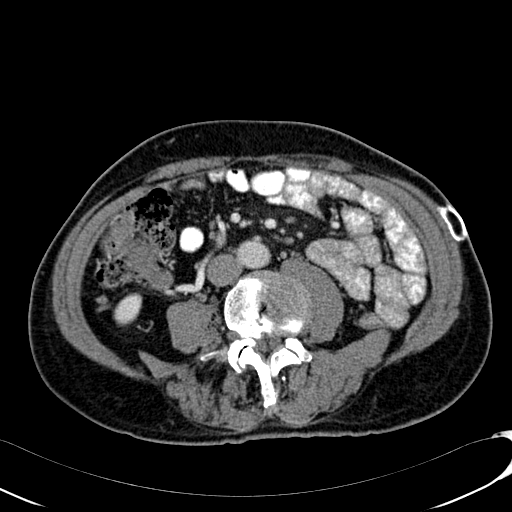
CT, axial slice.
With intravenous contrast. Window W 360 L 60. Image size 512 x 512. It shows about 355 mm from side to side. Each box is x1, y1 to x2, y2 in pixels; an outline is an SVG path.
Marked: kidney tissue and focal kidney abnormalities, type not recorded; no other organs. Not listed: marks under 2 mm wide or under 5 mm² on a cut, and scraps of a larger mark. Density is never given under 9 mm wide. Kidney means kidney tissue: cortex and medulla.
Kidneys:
The right renal parenchyma is at x1=114 y1=293 x2=144 y2=327, at the level of its lower pole. The left kidney is not seen on this cut.
No lesion is recorded in the right kidney on this cut.